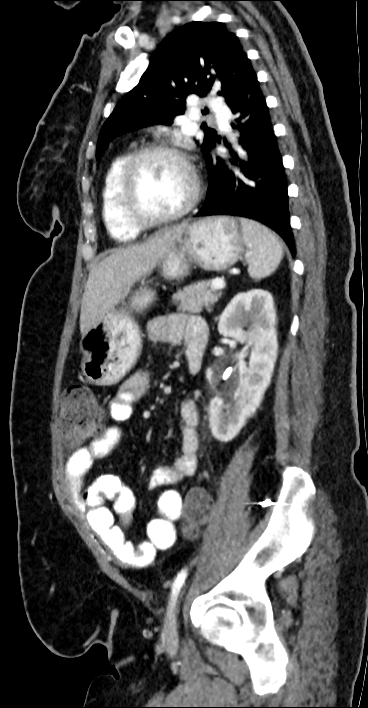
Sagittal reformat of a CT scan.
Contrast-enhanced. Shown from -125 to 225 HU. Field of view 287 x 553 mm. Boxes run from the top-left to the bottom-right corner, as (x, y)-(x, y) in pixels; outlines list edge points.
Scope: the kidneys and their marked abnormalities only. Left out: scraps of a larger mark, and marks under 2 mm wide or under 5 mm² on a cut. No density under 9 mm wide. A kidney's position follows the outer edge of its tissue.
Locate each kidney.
Left kidney tissue: outline (253, 288) (265, 289) (271, 293) (275, 303) (276, 335) (278, 343) (275, 368) (271, 382) (267, 387) (256, 412) (245, 423) (238, 435) (231, 441) (222, 443) (217, 441) (212, 436) (209, 416) (210, 404) (213, 398) (220, 398) (227, 404) (231, 403) (242, 376) (248, 367) (251, 349) (245, 347) (241, 342) (236, 342) (233, 339) (222, 337) (218, 332) (218, 319) (236, 294) (248, 291).
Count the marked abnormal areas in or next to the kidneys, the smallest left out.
None.
No focal lesion is recorded in the left kidney on this cut.